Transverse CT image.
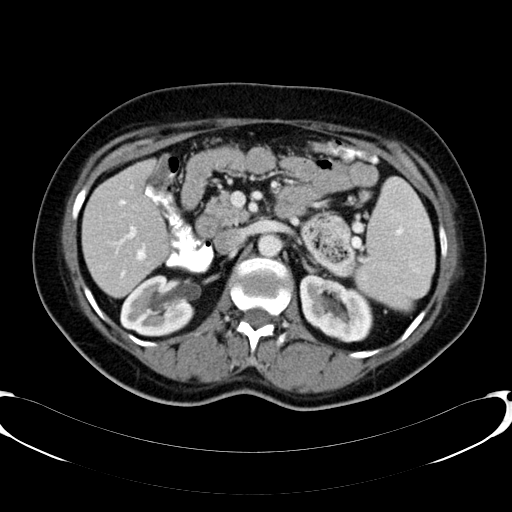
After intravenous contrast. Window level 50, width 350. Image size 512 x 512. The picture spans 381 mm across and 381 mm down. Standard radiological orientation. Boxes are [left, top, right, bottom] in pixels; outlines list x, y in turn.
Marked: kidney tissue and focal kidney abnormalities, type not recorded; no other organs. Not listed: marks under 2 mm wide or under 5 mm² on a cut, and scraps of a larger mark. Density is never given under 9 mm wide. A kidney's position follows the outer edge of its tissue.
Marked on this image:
The right renal parenchyma is at [118, 274, 196, 338]. Left kidney [298, 274, 374, 344], cut through its upper pole.
No abnormality is recorded in either kidney on this cut.